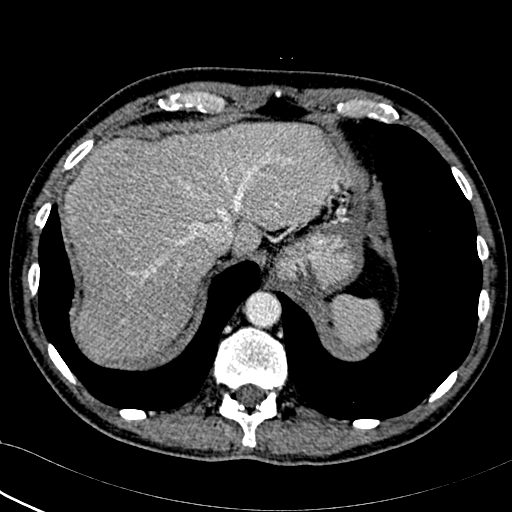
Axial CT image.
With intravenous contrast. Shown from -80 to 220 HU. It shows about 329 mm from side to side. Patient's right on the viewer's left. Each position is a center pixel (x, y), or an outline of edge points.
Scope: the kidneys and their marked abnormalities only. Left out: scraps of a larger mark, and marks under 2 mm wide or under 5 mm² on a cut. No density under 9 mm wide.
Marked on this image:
The slice lies above the level of the kidney, by roughly 3 cm; no kidney tissue is cut.